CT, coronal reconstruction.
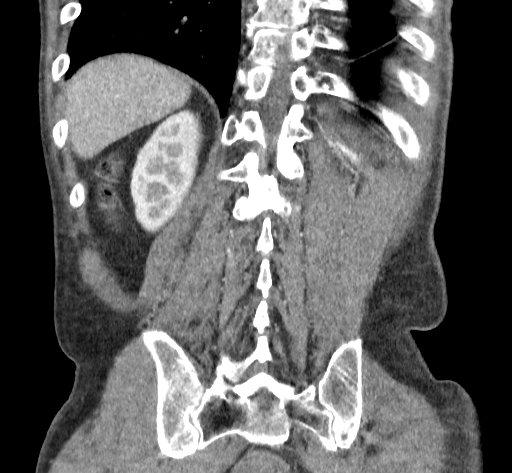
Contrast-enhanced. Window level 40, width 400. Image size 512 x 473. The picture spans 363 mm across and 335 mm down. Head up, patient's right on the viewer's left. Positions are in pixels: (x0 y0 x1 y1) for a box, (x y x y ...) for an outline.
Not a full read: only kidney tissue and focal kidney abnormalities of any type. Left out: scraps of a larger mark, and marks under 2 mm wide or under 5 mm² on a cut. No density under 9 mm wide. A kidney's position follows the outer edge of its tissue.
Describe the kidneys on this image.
The right renal parenchyma is at (129 110 202 232). The left kidney is not seen on this cut.
- Focal abnormality of the right kidney, at (151 184 161 197); only its edge is cut here.